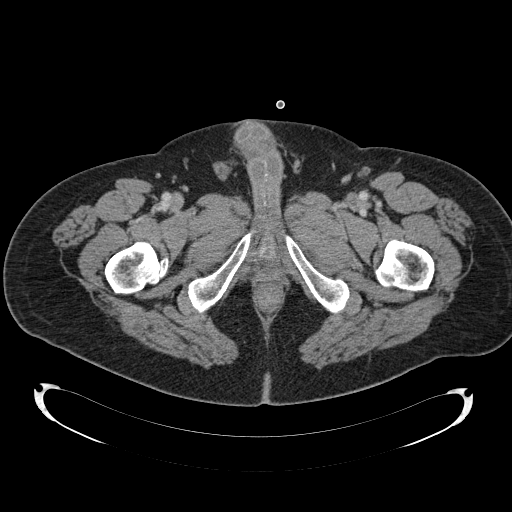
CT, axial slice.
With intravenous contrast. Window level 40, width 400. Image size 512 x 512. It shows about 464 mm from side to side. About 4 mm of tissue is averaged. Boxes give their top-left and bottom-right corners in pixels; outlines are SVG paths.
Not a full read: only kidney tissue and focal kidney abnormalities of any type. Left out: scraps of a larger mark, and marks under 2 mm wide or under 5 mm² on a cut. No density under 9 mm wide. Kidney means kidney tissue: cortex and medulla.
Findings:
The slice lies below the level of the kidneys, by about 24 cm; no kidney tissue is cut.